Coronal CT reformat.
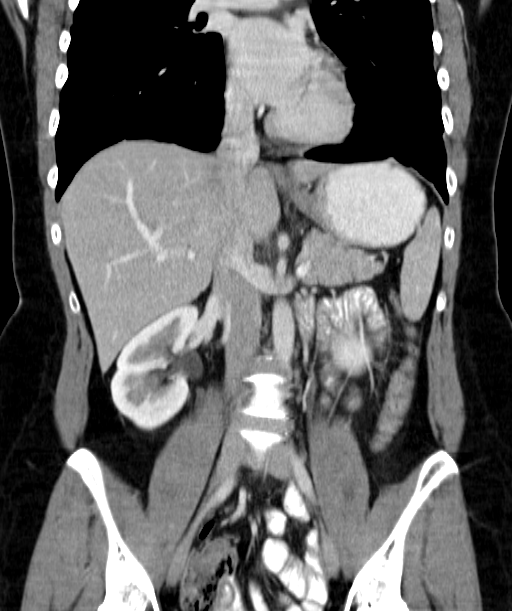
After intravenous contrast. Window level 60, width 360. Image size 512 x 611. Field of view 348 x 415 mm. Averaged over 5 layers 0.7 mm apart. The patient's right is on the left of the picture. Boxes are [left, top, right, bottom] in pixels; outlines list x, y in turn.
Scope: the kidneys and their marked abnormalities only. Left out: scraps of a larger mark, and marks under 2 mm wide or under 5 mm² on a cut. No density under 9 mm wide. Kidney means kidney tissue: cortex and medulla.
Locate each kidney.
The right renal parenchyma is at [108, 305, 201, 430]. The left renal parenchyma is at [334, 333, 373, 375].
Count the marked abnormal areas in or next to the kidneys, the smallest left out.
None.
No abnormality is recorded in either kidney on this cut.